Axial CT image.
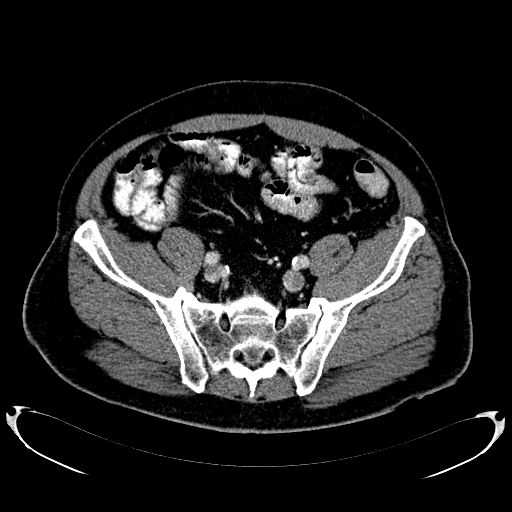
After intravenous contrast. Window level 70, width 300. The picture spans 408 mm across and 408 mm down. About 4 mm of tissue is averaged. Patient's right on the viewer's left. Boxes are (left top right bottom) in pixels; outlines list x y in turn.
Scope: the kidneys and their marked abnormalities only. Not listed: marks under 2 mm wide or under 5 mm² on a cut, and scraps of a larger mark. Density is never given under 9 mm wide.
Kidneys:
This slice is roughly 6 cm below the level of the kidneys and shows no kidney.